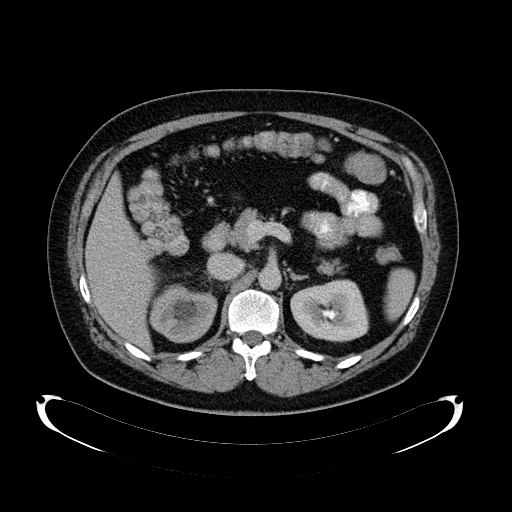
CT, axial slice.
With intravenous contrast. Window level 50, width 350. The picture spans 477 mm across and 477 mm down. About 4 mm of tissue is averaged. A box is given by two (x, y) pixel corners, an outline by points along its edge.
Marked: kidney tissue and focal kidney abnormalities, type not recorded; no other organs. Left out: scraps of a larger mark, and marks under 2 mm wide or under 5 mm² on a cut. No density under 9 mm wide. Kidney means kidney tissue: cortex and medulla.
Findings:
Right kidney (149, 284)-(219, 345), cut through its upper pole. Left kidney (289, 279)-(370, 343).
No focal abnormality is recorded in the left kidney on this cut.